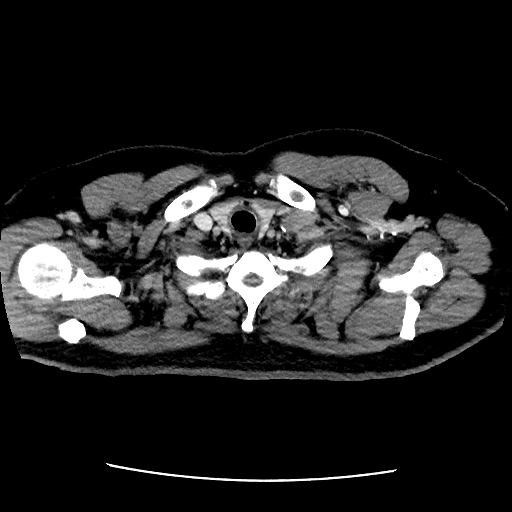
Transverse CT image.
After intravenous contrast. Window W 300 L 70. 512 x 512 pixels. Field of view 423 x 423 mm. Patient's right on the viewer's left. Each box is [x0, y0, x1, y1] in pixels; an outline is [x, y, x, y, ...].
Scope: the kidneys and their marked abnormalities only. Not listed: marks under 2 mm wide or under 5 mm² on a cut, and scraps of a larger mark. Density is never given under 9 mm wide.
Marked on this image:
The slice lies above the level of the kidneys, by roughly 27 cm; no kidney tissue is cut.